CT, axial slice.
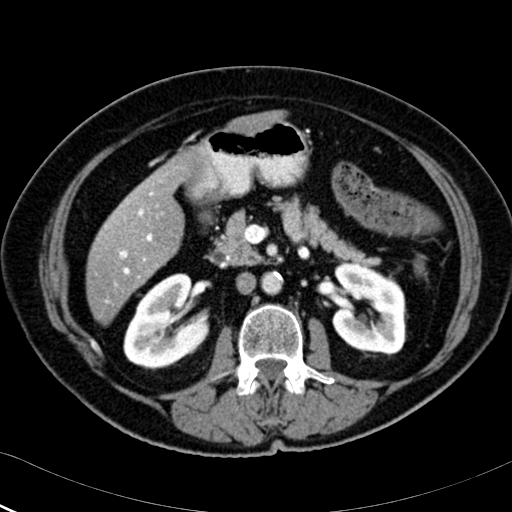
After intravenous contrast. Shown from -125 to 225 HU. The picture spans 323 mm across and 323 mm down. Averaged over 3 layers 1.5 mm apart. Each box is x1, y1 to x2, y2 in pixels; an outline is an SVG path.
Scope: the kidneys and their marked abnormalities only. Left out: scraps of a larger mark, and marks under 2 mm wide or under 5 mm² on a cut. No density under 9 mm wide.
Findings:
Right kidney x1=122 y1=272 x2=210 y2=369, at the level of its mid portion. Left kidney tissue: x1=331 y1=263 x2=407 y2=355.
No focal abnormality is marked in either kidney on this image.